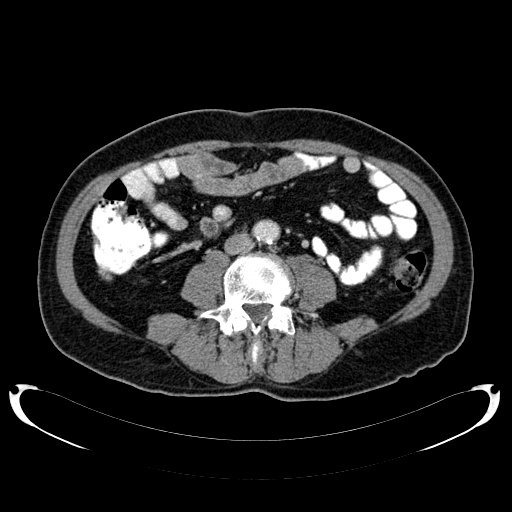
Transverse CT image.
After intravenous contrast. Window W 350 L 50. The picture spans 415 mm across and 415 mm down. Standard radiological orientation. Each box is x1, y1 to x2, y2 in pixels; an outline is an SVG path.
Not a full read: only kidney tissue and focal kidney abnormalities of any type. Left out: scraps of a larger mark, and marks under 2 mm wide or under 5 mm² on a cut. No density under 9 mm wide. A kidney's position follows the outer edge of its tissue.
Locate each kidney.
No kidney is on this slice, which lies less than 3 cm below the level of the kidneys.
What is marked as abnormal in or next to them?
None.